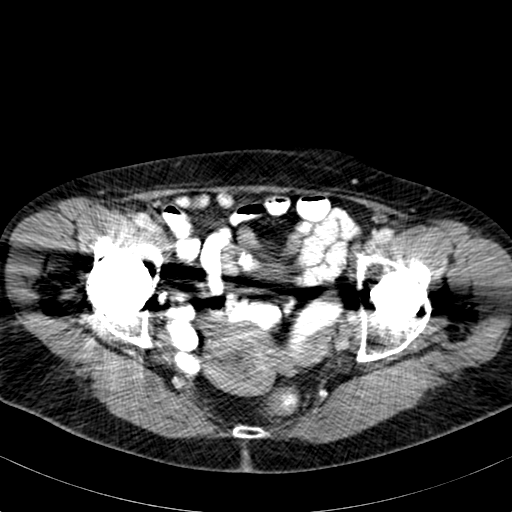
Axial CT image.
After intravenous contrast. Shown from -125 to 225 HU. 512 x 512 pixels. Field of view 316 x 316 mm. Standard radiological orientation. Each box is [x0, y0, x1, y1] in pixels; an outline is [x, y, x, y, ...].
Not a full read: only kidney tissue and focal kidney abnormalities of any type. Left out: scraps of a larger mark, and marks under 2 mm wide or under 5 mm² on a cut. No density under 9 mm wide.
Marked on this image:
The slice lies below the level of the kidneys, by about 15 cm; no kidney tissue is cut.